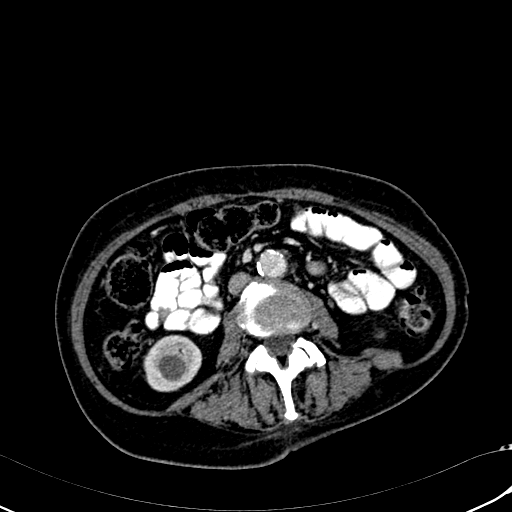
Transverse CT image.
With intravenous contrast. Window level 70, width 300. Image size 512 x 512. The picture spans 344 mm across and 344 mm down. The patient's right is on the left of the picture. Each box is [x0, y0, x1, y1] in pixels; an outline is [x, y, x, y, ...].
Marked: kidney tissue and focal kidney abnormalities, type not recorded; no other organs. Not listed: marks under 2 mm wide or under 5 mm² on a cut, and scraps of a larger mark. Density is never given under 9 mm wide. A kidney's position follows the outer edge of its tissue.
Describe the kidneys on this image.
The right renal parenchyma is at [142, 334, 203, 395], at the level of its lower pole. Left kidney [373, 327, 386, 340].
17 x 16 mm lesion of the right kidney, at [159, 355, 185, 381]; attenuation near 25 HU, hypodense to the adjacent parenchyma (125 HU).
No lesion is recorded in the left kidney on this cut.